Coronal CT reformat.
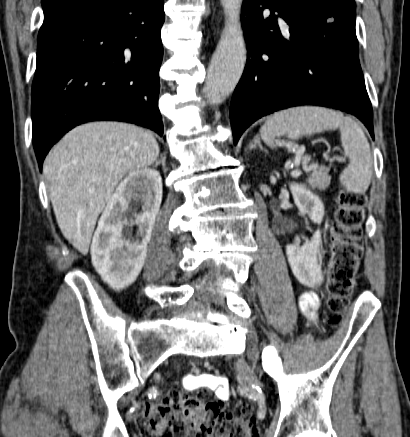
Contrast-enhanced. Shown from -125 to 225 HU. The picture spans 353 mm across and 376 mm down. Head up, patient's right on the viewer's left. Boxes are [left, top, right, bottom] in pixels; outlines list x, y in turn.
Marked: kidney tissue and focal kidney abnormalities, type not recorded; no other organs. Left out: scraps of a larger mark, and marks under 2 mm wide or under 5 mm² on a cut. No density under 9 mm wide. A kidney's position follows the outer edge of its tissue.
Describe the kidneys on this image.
Right kidney [89, 167, 164, 293]. Left kidney tissue: in two parts, outline [318, 228, 321, 230, 322, 240, 320, 250, 322, 282, 319, 282, 315, 287, 306, 287, 303, 284, 301, 284, 294, 276, 286, 256, 286, 246, 300, 246, 304, 242, 309, 240] and outline [291, 183, 297, 183, 301, 186, 305, 186, 310, 190, 312, 190, 317, 195, 319, 195, 324, 204, 323, 219, 319, 225, 314, 223, 306, 214, 302, 214, 294, 204, 290, 187].
| Finding and side | Description | Size on this cut | Attenuation | Position |
|---|---|---|---|---|
| lesion, right kidney | seen only at its margin on this cut | - | - | [131, 184, 144, 201] |
| lesion, left kidney | only its edge is cut here | - | - | [314, 280, 322, 290] |